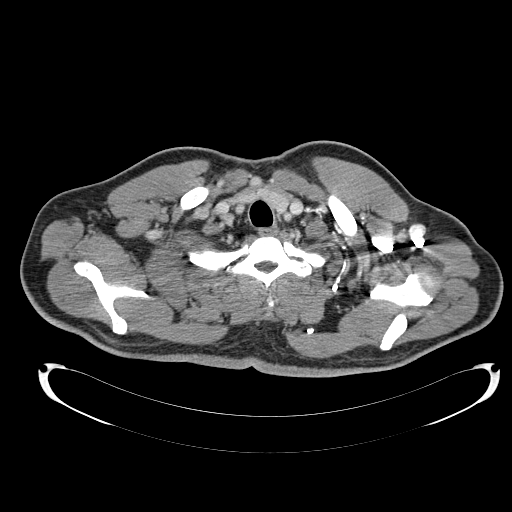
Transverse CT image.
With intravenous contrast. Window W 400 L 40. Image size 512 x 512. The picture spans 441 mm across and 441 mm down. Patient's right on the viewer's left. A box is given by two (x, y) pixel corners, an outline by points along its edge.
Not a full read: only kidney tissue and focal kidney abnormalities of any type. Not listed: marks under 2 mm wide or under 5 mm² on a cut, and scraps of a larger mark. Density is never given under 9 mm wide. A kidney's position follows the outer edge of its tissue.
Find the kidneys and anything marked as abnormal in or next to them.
No kidney is on this slice, which lies roughly 24 cm above the level of the kidneys.